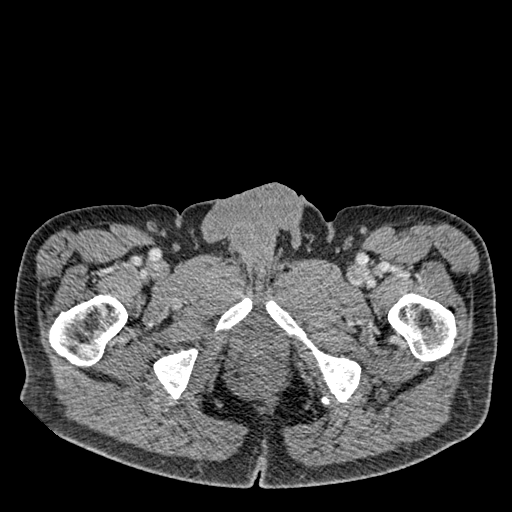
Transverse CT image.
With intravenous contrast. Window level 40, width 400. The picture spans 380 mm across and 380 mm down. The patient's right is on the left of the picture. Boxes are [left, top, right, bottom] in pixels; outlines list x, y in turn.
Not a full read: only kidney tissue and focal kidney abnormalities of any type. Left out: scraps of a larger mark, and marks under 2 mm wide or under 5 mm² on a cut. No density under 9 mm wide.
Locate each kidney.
No kidney is on this slice, which lies about 20 cm below the level of the kidney.
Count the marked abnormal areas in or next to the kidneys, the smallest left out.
None.